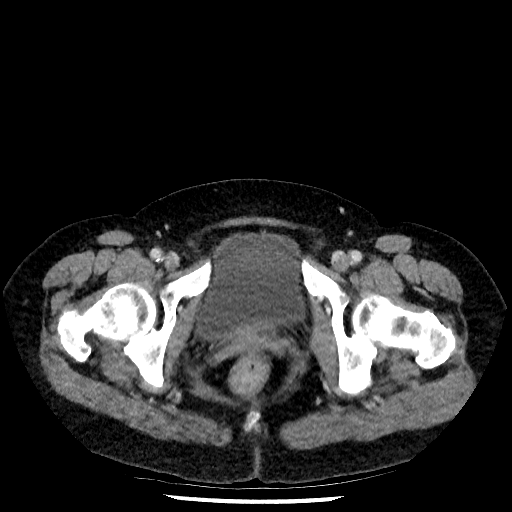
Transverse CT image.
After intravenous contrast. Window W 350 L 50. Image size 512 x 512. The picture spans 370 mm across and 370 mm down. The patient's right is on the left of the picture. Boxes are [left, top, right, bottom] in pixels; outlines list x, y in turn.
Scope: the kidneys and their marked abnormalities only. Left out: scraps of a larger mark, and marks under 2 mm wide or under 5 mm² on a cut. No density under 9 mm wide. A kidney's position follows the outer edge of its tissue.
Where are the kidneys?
The slice lies below the level of the kidneys, by about 15 cm; no kidney tissue is cut.
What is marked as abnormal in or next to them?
None.